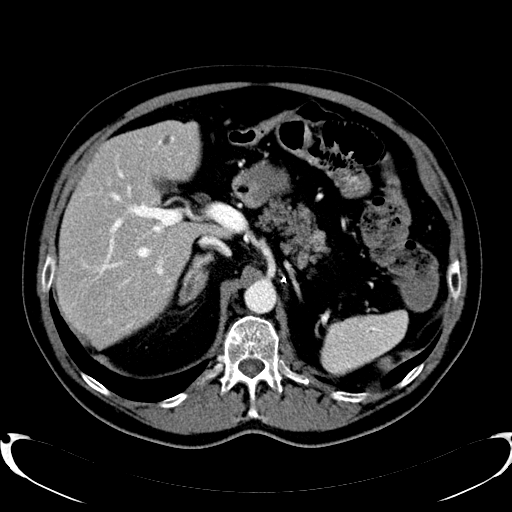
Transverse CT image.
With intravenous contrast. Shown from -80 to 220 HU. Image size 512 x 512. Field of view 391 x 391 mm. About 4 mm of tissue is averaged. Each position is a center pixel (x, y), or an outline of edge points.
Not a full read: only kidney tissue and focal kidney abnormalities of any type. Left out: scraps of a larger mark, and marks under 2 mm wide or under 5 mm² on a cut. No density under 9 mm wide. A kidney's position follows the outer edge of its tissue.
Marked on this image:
No kidney is on this slice, which lies less than 3 cm above the level of the kidney.